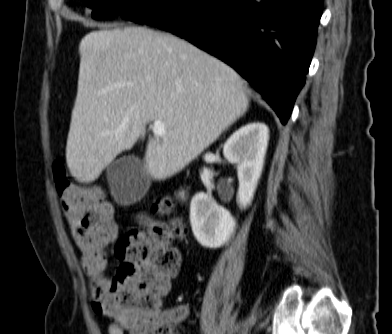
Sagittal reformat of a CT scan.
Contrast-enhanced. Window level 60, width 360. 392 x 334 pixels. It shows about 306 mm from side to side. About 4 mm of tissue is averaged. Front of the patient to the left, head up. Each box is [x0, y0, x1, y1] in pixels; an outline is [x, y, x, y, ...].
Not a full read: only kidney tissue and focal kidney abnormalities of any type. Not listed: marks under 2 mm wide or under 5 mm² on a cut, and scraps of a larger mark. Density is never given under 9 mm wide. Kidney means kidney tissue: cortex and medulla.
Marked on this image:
Right kidney tissue: in two parts, outline [197, 192, 210, 192, 211, 197, 221, 206, 226, 208, 235, 219, 235, 228, 231, 236, 222, 246, 218, 248, 209, 249, 204, 246, 201, 246, 193, 232, 190, 221, 190, 205] and outline [253, 121, 258, 121, 267, 126, 269, 131, 269, 140, 265, 153, 264, 165, 254, 195, 250, 203, 246, 207, 242, 207, 238, 201, 238, 192, 240, 186, 237, 176, 236, 165, 227, 161, 223, 154, 223, 146, 228, 138, 235, 131].
The right kidney shows no marked focal lesion here.